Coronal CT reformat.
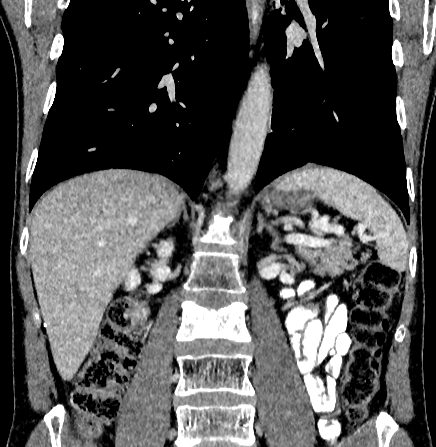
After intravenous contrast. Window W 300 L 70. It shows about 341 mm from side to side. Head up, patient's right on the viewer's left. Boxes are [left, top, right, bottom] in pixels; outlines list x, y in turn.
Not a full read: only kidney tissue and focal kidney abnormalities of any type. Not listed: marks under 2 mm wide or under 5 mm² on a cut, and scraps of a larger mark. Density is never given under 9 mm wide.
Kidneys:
Right kidney tissue: in two parts, [124, 270, 141, 292] and [156, 241, 176, 257]. The left kidney is not seen on this cut.
No lesion is recorded in the right kidney on this cut.